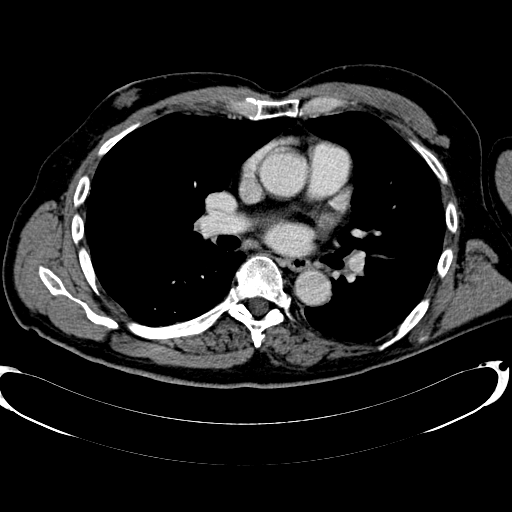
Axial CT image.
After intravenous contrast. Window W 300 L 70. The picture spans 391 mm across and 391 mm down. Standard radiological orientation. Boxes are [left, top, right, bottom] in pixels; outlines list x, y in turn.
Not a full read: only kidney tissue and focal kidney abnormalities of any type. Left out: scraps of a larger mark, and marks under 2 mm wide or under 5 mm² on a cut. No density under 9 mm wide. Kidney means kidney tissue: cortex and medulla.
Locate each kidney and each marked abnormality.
No kidney is on this slice, which lies roughly 15 cm above the level of the kidneys.